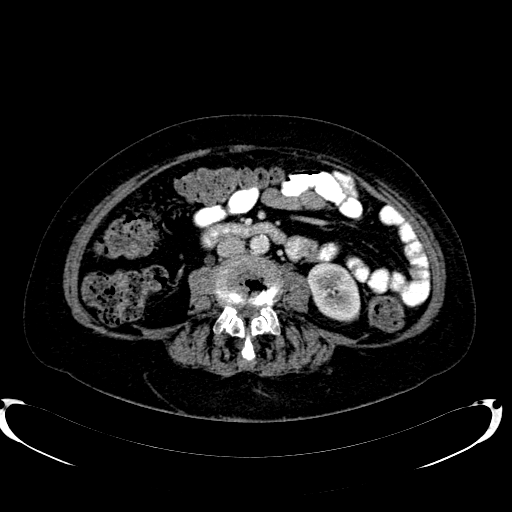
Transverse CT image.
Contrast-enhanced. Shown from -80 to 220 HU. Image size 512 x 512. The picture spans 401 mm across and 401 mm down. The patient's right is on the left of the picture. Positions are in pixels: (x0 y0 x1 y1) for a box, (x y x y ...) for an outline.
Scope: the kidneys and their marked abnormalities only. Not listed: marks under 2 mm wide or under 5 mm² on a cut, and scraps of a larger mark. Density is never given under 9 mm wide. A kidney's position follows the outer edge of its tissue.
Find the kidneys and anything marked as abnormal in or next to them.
The right kidney is not seen on this cut. The left renal parenchyma is at (306 262 362 324), at the level of its lower pole.
No lesion is recorded in the left kidney on this cut.